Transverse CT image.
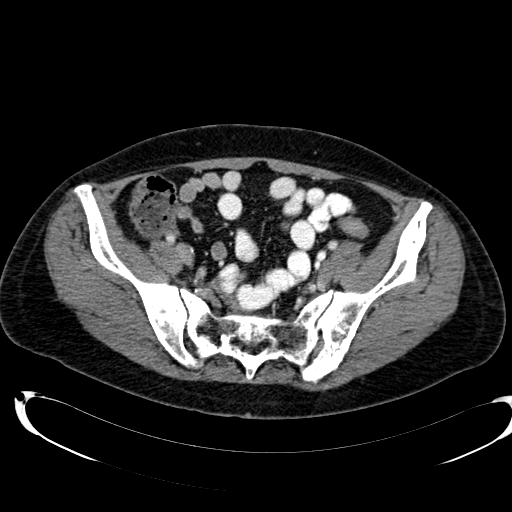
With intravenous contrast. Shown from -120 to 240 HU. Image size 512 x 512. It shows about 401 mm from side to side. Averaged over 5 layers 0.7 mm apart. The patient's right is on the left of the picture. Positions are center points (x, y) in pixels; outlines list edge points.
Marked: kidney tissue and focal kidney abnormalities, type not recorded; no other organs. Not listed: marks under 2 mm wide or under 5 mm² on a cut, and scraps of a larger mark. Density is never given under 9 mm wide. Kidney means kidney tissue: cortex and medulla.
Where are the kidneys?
No kidney is on this slice, which lies about 6 cm below the level of the kidneys.
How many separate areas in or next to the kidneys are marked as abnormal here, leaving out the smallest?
None.